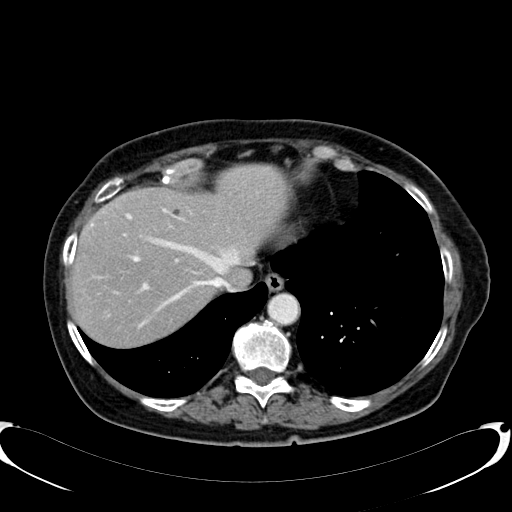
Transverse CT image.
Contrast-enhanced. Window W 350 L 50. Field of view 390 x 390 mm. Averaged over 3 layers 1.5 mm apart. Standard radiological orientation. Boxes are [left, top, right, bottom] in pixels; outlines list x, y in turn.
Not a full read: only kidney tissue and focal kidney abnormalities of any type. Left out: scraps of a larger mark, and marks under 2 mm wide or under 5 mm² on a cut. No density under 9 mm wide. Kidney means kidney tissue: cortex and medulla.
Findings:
The slice lies above the level of the kidney, by about 5 cm; no kidney tissue is cut.